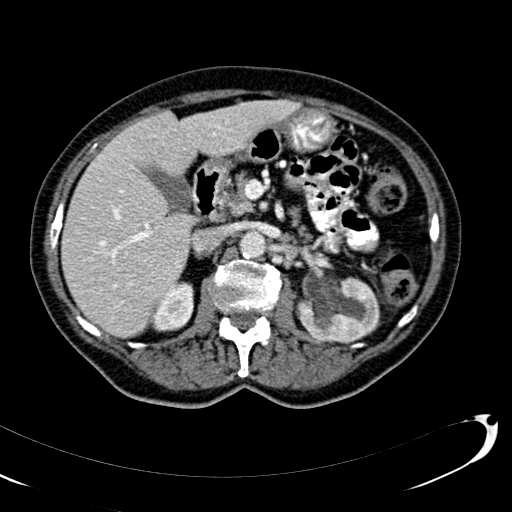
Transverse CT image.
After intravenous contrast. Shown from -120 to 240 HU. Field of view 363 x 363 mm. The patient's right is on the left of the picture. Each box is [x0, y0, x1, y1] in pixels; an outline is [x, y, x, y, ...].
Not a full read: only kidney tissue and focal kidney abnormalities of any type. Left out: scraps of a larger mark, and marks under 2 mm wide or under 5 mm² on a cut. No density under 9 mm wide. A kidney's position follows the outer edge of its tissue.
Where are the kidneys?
Right kidney tissue: outline [182, 284, 188, 284, 192, 286, 194, 306, 190, 319, 179, 329, 164, 331, 155, 329, 154, 315, 157, 311, 159, 303, 164, 298, 166, 292], cut through its upper third. Left kidney tissue: outline [347, 278, 360, 279, 362, 282, 370, 286, 371, 290, 374, 292, 375, 297, 378, 300, 379, 306, 379, 322, 377, 329, 372, 333, 368, 334, 367, 336, 354, 341, 353, 343, 340, 343, 339, 341, 320, 341, 315, 339, 300, 322, 298, 308, 299, 303, 312, 303, 312, 308, 315, 315, 317, 317, 324, 317, 325, 319, 327, 319, 328, 322, 331, 317, 337, 315, 359, 315, 362, 309, 361, 307, 354, 300, 344, 298, 343, 293, 341, 292, 341, 282], cut through its middle third.
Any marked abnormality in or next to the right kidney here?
None to list on this cut.
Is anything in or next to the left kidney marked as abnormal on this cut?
No. No focal abnormality is recorded in the left kidney on this cut.